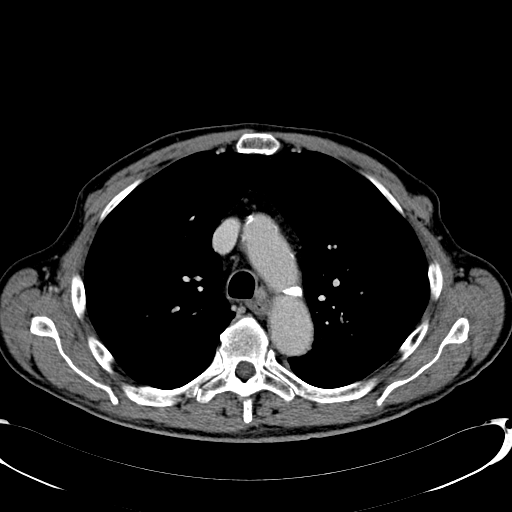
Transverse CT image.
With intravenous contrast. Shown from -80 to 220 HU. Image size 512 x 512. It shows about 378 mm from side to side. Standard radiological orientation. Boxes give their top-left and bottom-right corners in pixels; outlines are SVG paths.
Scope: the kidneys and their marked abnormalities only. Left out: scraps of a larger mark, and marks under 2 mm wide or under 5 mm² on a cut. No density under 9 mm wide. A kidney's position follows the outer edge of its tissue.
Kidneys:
The slice lies above the level of the kidneys, by about 22 cm; no kidney tissue is cut.